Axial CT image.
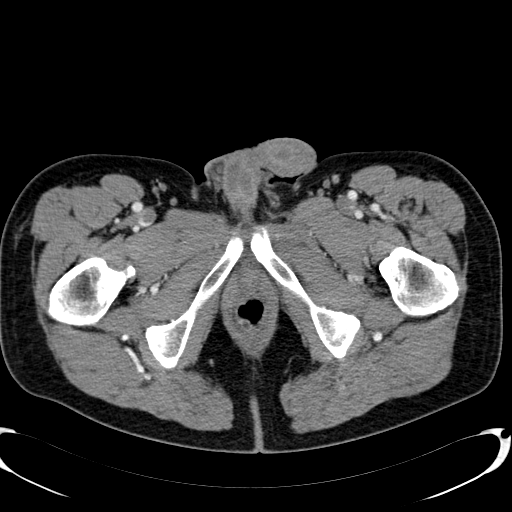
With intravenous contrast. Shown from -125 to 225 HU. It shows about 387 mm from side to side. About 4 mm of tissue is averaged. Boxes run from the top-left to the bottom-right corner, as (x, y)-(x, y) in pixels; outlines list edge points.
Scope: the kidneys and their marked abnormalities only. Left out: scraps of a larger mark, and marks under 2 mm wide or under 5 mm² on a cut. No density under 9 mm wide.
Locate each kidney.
No kidney is on this slice, which lies roughly 27 cm below the level of the kidney.
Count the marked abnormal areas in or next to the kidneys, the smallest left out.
None.